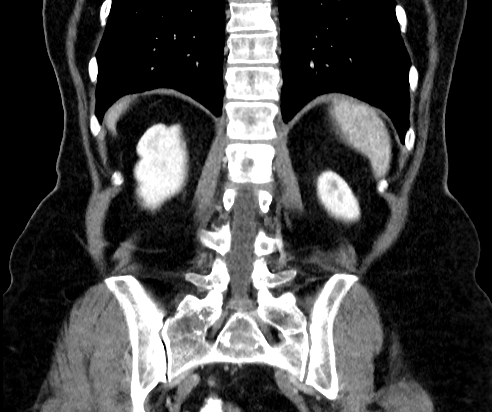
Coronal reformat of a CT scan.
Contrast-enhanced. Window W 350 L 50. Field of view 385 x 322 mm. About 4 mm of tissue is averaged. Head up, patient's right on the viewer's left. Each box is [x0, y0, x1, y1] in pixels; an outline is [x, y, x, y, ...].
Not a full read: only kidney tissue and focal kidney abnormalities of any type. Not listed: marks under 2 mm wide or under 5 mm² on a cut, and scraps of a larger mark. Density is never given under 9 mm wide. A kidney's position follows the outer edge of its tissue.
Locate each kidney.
Right kidney tissue: outline [158, 123, 165, 124, 168, 128, 170, 128, 172, 126, 182, 127, 181, 134, 183, 137, 183, 142, 186, 146, 185, 166, 187, 176, 184, 181, 183, 188, 180, 191, 170, 196, 163, 205, 153, 208, 145, 207, 139, 198, 139, 186, 135, 177, 135, 166, 141, 159, 137, 149, 138, 144, 146, 132]. Left kidney tissue: outline [325, 172, 332, 172, 342, 177, 351, 190, 360, 207, 360, 214, 357, 220, 337, 217, 324, 205, 318, 191, 318, 186, 320, 176].
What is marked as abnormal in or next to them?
No focal abnormality is marked in the left kidney on this image.